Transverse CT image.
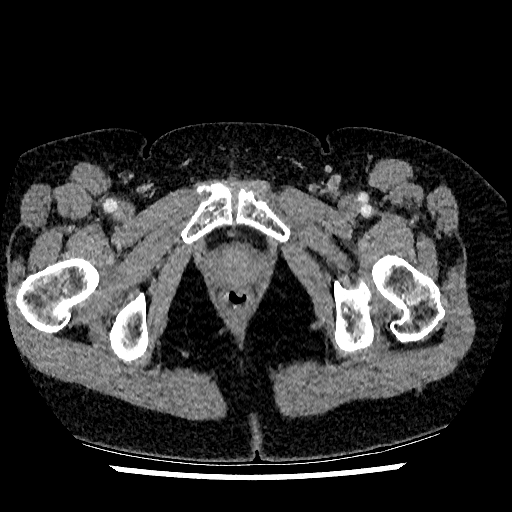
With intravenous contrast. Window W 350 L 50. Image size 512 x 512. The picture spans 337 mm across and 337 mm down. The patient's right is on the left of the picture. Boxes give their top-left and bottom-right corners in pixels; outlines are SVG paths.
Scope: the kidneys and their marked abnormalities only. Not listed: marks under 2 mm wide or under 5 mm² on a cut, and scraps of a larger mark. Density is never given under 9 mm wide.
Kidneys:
This slice is about 20 cm below the level of the kidneys and shows no kidney.